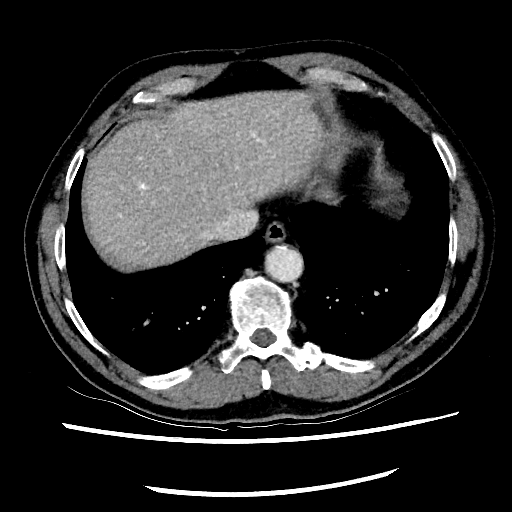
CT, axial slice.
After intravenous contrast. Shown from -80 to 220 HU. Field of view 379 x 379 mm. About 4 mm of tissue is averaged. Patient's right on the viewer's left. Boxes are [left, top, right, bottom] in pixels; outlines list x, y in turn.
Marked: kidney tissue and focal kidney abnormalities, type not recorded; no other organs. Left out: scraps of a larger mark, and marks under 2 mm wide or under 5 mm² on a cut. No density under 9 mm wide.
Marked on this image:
The slice lies above the level of the kidneys, by roughly 6 cm; no kidney tissue is cut.